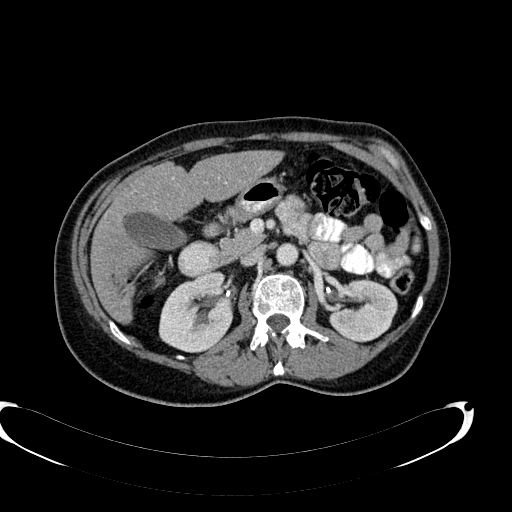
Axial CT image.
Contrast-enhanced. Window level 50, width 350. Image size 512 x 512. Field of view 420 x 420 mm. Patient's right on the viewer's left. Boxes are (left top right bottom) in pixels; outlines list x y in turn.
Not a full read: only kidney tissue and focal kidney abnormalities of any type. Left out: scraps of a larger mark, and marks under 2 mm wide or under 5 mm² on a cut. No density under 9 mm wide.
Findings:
Right kidney tissue: outline (208 273 220 273 223 278 223 282 218 288 208 292 204 296 198 297 197 299 191 302 189 306 191 308 194 307 197 310 196 322 193 326 194 328 195 329 198 326 205 325 208 323 210 311 220 300 231 301 231 311 233 318 227 332 216 344 209 347 205 351 190 353 178 349 161 338 161 315 163 307 165 306 168 297 178 286 184 283 192 282 193 280 199 278 200 276 204 276), at the level of its mid portion. Left kidney tissue: outline (354 280 371 280 372 282 384 285 395 295 398 306 389 329 378 338 369 341 363 341 361 343 360 341 355 341 346 338 337 330 334 329 329 322 329 316 333 312 346 310 360 310 367 303 367 301 365 299 351 299 345 294 346 284 353 282), at the level of its mid portion.
No focal abnormality is marked in either kidney on this image.